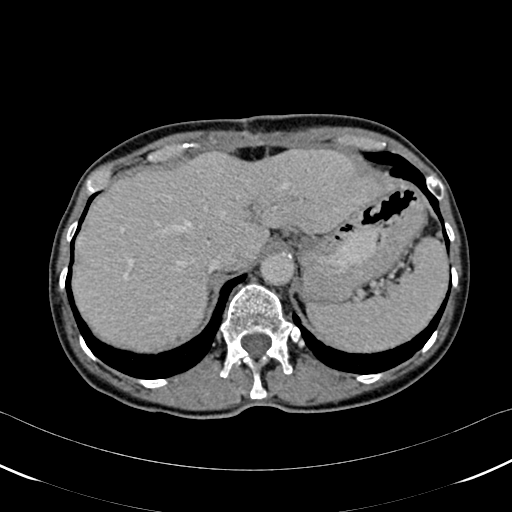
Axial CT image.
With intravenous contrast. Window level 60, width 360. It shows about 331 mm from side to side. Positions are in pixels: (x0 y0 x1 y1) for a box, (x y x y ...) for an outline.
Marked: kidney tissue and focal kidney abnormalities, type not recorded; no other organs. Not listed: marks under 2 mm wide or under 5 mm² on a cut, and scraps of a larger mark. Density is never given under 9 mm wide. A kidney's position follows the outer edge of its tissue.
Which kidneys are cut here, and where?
This slice is less than 3 cm above the level of the kidneys and shows no kidney.
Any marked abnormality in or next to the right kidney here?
No.
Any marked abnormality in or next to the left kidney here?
No.